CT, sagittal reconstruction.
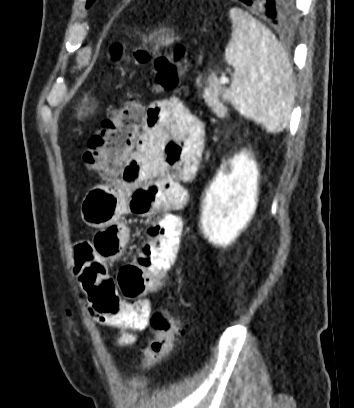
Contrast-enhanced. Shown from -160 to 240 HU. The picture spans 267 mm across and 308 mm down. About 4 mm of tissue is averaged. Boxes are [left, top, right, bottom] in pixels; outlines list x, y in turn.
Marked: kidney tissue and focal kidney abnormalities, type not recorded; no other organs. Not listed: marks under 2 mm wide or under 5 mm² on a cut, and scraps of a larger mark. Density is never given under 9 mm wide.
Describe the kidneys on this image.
Left kidney tissue: outline [242, 152, 248, 153, 253, 158, 259, 172, 255, 210, 247, 225, 230, 244, 223, 246, 214, 245, 207, 239, 201, 229, 202, 201, 207, 188, 215, 178, 216, 174, 221, 171, 224, 175, 229, 175, 234, 168, 230, 160].
| Finding | Site and notes | Size | Density | Location |
|---|---|---|---|---|
| focal abnormality, left kidney | anterior part | 11 x 10 mm | about 60 HU inside, darker than the nearby kidney tissue (about 225 HU) | [220, 161, 235, 177] |